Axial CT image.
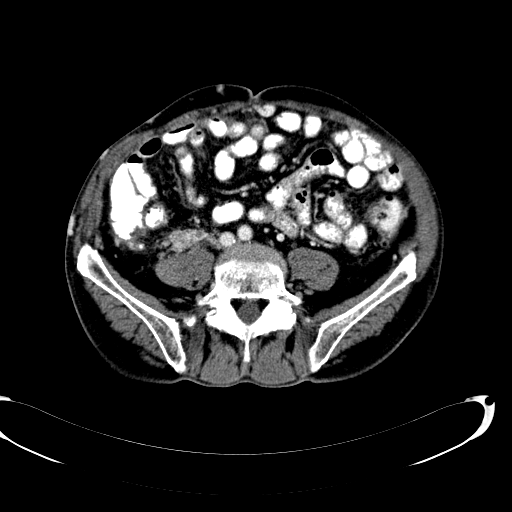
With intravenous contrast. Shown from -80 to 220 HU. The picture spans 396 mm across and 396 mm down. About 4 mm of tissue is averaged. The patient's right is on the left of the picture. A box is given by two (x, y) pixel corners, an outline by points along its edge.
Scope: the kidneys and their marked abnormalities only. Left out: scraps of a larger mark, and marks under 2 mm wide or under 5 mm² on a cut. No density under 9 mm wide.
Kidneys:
No kidney is on this slice, which lies roughly 3 cm below the level of the kidney.